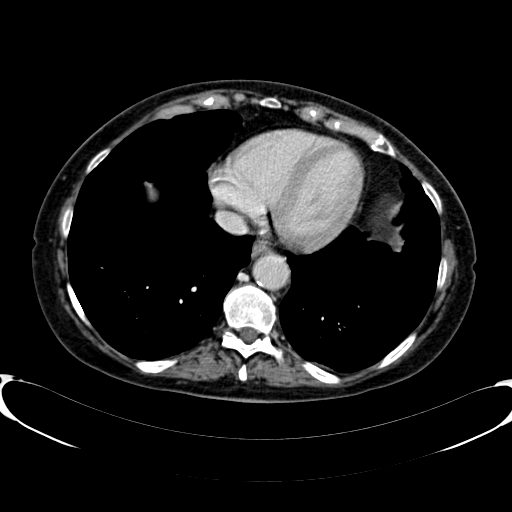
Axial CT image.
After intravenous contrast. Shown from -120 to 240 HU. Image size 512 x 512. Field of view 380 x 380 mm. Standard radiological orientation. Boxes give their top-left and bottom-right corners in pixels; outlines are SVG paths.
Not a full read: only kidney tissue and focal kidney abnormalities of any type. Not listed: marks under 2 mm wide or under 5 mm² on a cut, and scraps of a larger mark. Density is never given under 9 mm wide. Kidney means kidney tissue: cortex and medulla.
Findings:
No kidney is on this slice, which lies roughly 10 cm above the level of the kidney.